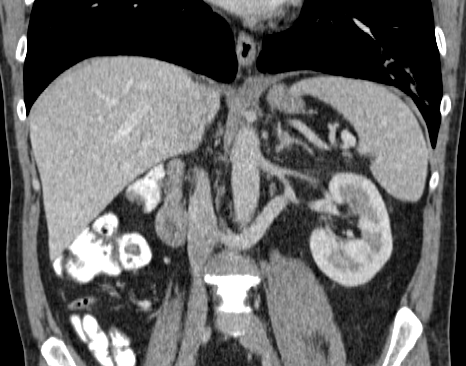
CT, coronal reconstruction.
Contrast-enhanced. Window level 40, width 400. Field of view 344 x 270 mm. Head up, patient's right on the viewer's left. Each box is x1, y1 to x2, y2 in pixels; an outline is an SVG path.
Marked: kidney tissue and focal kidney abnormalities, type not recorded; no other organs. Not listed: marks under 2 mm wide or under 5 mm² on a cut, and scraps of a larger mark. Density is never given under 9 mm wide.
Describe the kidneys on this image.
The right kidney is not seen on this cut. Left kidney tissue: outline M336 173H355L357 175L366 177L370 181H372L378 192L380 193L381 198L384 201L385 208L387 210L389 217L393 242L392 254L383 268L369 282L362 286H357L351 289L334 282L320 270L312 258L311 247L309 245L311 236L315 230H326L328 232H331L340 242H349L351 240H355L360 233L361 231L359 227L358 216L350 209L348 205H338L335 203L330 195V181Z.
No focal lesion is recorded in the left kidney on this cut.